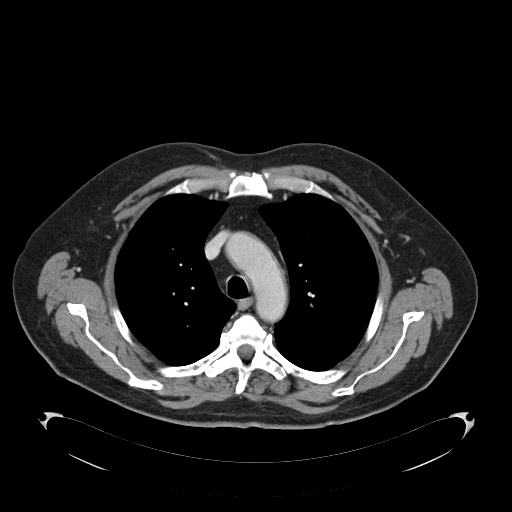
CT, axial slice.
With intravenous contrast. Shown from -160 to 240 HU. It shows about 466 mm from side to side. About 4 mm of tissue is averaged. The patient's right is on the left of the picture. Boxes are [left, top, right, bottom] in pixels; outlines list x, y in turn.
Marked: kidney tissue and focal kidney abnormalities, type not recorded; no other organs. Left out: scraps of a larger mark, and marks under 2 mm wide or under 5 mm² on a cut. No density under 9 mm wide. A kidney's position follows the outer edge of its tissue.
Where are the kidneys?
No kidney is on this slice, which lies roughly 24 cm above the level of the kidneys.
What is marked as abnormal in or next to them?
None.